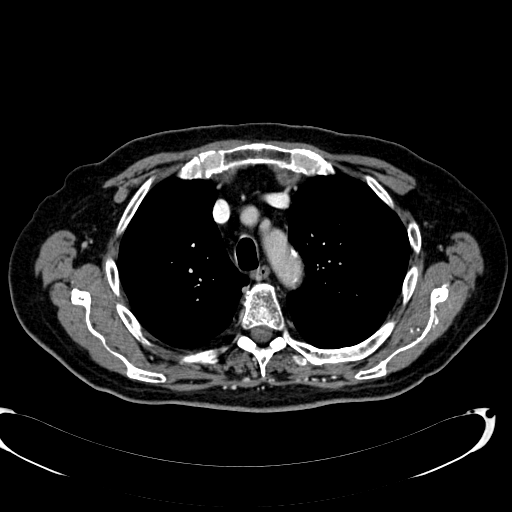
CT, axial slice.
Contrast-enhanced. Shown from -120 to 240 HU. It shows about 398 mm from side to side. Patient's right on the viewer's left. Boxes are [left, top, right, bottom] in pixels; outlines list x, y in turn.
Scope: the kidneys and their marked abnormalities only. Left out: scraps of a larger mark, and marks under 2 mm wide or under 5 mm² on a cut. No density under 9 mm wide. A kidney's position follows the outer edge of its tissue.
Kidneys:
The slice lies above the level of the kidneys, by about 20 cm; no kidney tissue is cut.